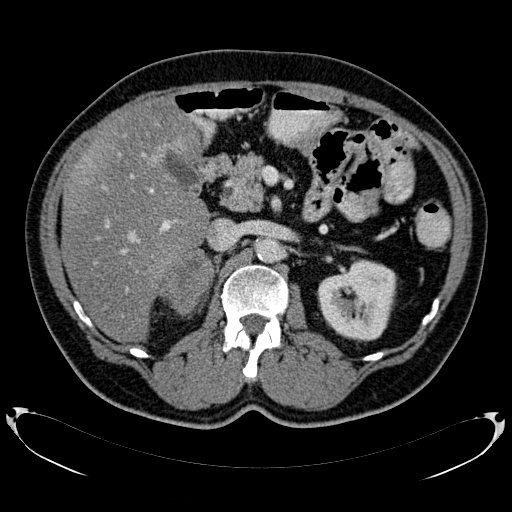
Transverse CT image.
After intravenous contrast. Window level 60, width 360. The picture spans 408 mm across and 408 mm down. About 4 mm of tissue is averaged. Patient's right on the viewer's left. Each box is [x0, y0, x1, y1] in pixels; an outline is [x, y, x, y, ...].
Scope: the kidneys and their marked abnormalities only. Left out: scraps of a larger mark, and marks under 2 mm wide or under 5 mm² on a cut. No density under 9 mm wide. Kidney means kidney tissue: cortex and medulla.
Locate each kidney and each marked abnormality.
No right kidney on this image. Left kidney tissue: outline [353, 261, 355, 266, 360, 263, 382, 265, 391, 270, 394, 273, 396, 279, 395, 295, 392, 300, 389, 312, 387, 314, 384, 327, 377, 337, 368, 340, 351, 338, 337, 331, 326, 319, 320, 305, 319, 286, 323, 281, 333, 276, 347, 276, 350, 272, 350, 266, 353, 266], cut through its upper pole.
The left kidney shows no marked focal lesion here.